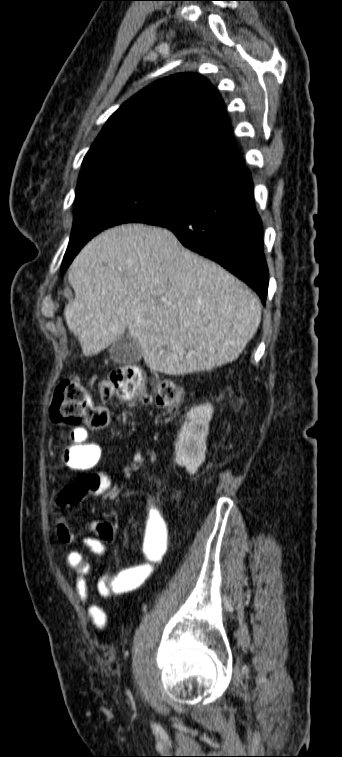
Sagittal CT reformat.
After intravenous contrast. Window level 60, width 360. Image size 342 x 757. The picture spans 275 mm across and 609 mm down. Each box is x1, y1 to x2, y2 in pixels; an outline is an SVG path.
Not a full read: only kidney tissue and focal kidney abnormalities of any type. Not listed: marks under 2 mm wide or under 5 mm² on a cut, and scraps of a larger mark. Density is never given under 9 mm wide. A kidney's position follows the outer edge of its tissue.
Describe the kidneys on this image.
Right kidney tissue: outline M203 403H211V418L206 435L205 460L197 472L190 473L187 472L185 468L179 466L175 462V442L184 424L185 416L191 410L198 406H201Z.
- Right renal lesion, at x1=172 y1=415 x2=183 y2=426; only its edge is cut here.
- Lesion of the right kidney, at x1=227 y1=390 x2=236 y2=398; only its edge is cut here.